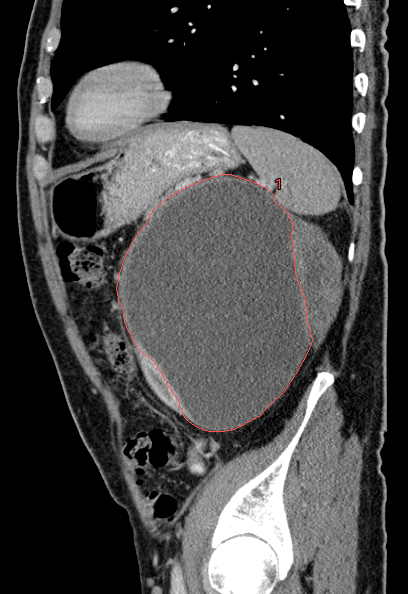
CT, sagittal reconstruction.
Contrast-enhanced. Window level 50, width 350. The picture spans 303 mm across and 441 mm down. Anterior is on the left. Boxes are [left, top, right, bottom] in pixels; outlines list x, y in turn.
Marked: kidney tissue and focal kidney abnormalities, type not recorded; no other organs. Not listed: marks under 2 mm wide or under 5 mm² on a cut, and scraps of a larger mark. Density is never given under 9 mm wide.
Left kidney tissue: in two parts, outline [126, 320, 129, 329, 139, 347, 158, 364, 166, 379, 169, 383, 168, 383, 172, 386, 173, 391, 176, 393, 181, 401, 185, 417, 177, 413, 165, 402, 141, 369, 131, 342, 131, 338, 126, 329, 124, 322] and outline [287, 212, 313, 224, 332, 243, 335, 252, 341, 260, 342, 293, 335, 310, 335, 317, 328, 327, 312, 343, 305, 319, 304, 299, 298, 288, 294, 275, 293, 255, 290, 240, 291, 225, 290, 220, 286, 215].
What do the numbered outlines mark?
1. 189 by 146 mm focal lesion of the left kidney, attenuation near 15 HU, close to water in density.